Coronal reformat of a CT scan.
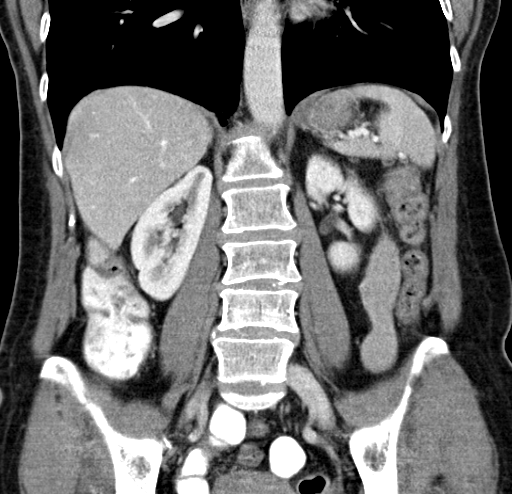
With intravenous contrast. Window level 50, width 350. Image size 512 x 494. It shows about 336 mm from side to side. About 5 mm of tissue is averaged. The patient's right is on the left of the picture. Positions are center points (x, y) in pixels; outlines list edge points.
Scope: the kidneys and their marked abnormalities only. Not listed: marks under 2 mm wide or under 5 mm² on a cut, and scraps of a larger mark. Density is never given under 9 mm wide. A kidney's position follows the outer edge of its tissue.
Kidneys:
Right kidney tissue: outline (200, 164) (211, 172) (213, 178) (209, 197) (208, 214) (196, 248) (187, 267) (187, 273) (180, 287) (170, 299) (159, 301) (147, 295) (139, 282) (139, 274) (132, 260) (132, 234) (137, 221) (143, 212) (165, 190) (174, 185) (191, 169). Left kidney tissue: in two parts, outline (314, 156) (322, 156) (326, 160) (337, 166) (342, 178) (345, 181) (347, 181) (351, 178) (356, 179) (360, 183) (363, 192) (374, 200) (376, 205) (376, 219) (368, 232) (360, 230) (353, 223) (349, 215) (349, 205) (346, 195) (341, 189) (338, 189) (325, 197) (317, 197) (309, 193) (306, 182) (307, 167) (309, 159) and outline (337, 243) (344, 243) (352, 245) (358, 254) (359, 257) (351, 270) (339, 271) (336, 269) (332, 263) (329, 257) (329, 252) (333, 245).
No focal lesion is recorded in either kidney on this cut.